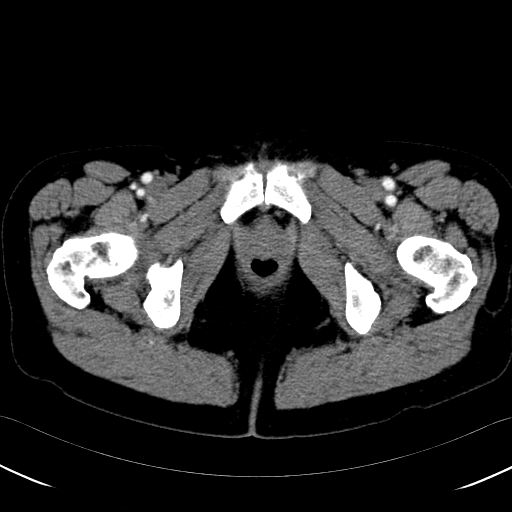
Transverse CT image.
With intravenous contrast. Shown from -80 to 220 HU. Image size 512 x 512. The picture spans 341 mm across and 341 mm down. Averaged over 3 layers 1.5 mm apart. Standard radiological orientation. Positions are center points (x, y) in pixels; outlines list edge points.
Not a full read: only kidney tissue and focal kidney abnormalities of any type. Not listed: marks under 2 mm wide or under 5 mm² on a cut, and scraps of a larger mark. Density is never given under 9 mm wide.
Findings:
No kidney is on this slice, which lies about 21 cm below the level of the kidneys.